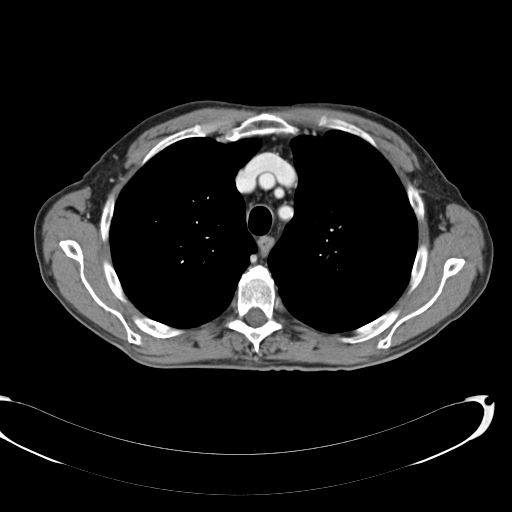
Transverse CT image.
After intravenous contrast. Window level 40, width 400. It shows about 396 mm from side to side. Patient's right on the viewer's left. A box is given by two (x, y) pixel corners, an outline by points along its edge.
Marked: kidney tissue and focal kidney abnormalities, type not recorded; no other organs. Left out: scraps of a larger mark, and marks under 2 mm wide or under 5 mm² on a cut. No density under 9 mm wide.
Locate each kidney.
This slice is roughly 20 cm above the level of the kidney and shows no kidney.
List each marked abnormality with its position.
None.